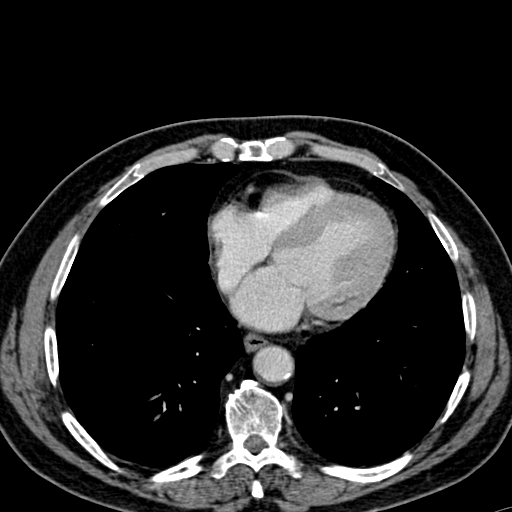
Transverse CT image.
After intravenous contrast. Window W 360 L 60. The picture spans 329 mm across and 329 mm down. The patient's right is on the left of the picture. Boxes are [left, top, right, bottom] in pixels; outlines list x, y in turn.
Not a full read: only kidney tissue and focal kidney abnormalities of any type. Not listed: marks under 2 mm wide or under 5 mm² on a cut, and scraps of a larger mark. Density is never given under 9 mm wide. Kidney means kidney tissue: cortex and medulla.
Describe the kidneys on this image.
The slice lies above the level of the kidneys, by about 7 cm; no kidney tissue is cut.